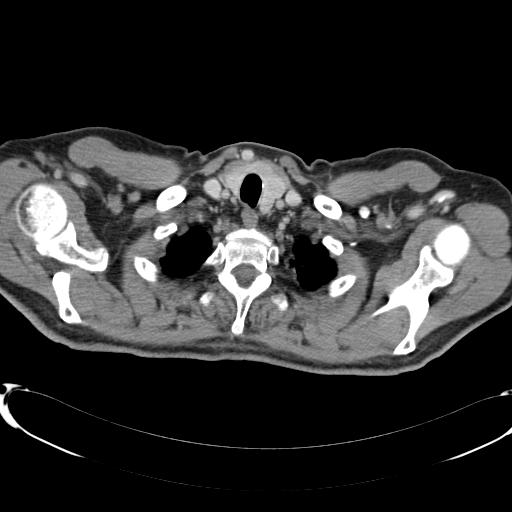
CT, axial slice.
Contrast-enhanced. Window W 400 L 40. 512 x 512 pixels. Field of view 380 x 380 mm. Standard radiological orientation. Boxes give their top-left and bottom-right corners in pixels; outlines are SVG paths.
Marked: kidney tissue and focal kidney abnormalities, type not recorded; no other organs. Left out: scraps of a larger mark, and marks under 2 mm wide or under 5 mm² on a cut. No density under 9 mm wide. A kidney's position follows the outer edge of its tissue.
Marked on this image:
The slice lies above the level of the kidney, by roughly 31 cm; no kidney tissue is cut.